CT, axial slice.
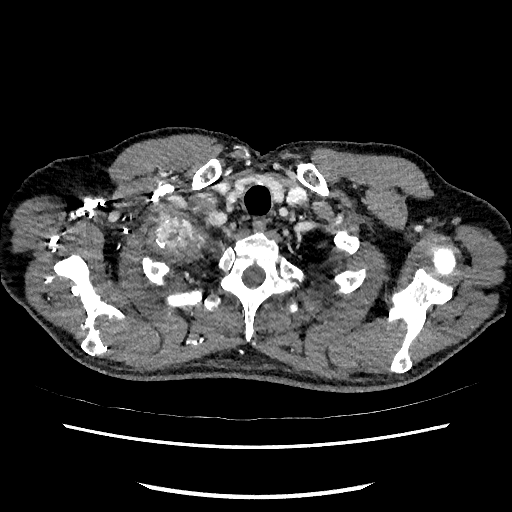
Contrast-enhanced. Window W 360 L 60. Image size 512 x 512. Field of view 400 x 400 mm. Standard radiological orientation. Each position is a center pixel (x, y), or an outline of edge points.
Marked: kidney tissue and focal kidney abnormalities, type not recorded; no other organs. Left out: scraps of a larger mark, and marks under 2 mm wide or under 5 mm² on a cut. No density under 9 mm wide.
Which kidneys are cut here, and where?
No kidney is on this slice, which lies roughly 24 cm above the level of the kidneys.
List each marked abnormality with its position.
None.